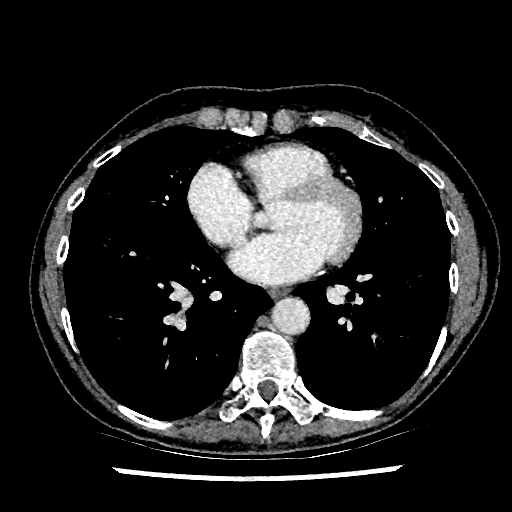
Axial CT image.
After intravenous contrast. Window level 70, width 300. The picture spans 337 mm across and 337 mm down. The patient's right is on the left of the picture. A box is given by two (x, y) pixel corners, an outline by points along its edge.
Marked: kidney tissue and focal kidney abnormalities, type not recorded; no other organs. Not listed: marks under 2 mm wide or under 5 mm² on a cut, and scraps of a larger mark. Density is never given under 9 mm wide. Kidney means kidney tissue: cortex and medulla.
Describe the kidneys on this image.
This slice is about 9 cm above the level of the kidneys and shows no kidney.